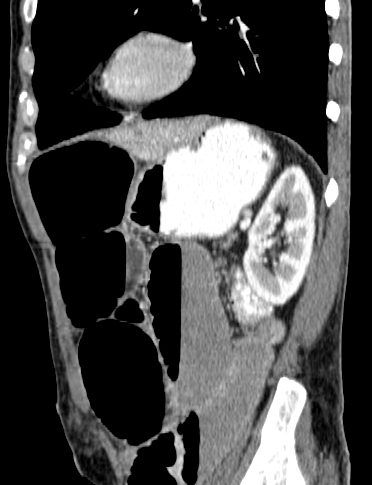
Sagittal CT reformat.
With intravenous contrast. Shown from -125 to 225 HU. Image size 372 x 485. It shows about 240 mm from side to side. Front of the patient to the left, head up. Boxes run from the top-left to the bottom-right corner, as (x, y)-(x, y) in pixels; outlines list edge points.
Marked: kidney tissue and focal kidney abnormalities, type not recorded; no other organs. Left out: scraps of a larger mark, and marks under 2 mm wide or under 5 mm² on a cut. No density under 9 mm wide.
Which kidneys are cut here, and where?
Left kidney (241, 163)-(316, 307).
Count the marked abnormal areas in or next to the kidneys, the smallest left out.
None.
The left kidney shows no marked abnormality here.